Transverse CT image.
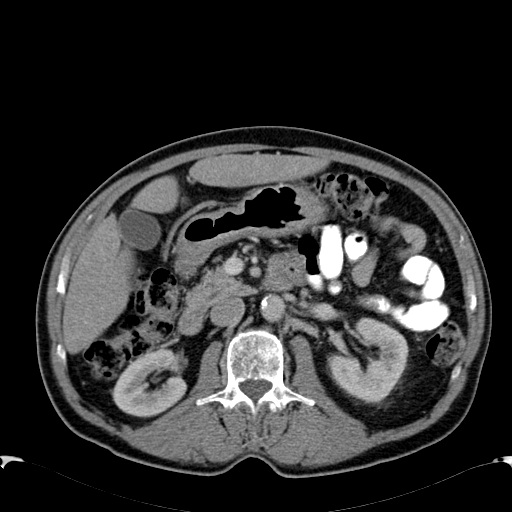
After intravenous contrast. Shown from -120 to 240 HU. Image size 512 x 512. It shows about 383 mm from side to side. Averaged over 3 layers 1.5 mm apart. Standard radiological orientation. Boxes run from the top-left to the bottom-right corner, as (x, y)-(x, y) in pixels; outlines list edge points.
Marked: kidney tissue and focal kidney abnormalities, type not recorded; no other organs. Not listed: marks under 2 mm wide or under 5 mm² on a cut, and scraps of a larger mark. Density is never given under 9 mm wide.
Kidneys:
Right kidney tissue: (111, 348)-(188, 419). Left kidney (326, 316)-(410, 403), at the level of its middle third.
No lesion is recorded in either kidney on this cut.